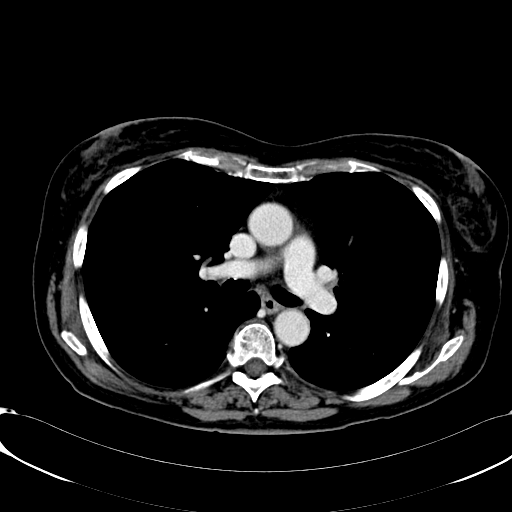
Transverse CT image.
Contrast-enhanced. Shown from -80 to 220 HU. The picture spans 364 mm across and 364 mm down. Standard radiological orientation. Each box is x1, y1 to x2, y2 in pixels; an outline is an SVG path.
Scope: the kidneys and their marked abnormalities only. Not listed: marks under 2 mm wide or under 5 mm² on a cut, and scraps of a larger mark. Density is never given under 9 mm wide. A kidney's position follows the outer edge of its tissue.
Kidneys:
No kidney is on this slice, which lies roughly 18 cm above the level of the kidneys.